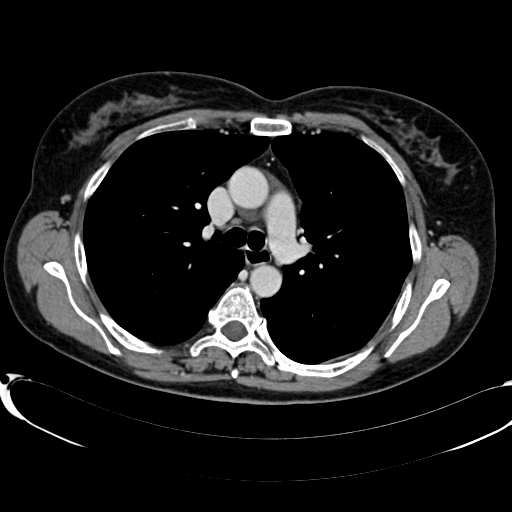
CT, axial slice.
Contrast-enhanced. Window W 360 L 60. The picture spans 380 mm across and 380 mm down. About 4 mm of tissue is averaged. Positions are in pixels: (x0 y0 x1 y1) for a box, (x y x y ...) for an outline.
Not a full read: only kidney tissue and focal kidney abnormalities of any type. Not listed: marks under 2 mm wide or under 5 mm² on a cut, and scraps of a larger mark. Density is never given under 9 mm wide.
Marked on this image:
This slice is about 19 cm above the level of the kidneys and shows no kidney.